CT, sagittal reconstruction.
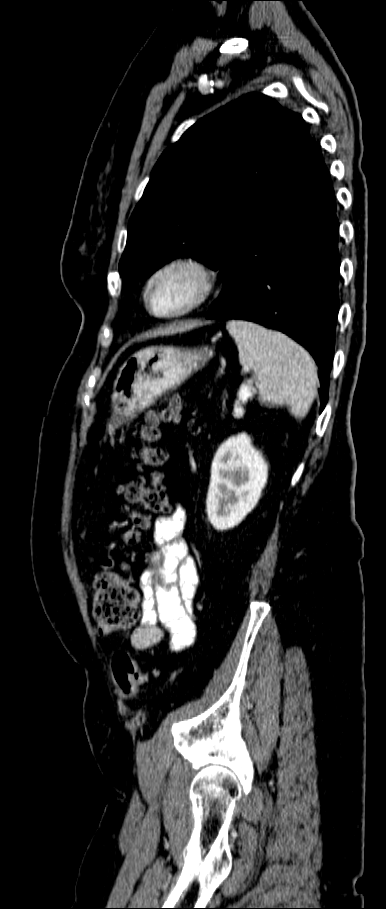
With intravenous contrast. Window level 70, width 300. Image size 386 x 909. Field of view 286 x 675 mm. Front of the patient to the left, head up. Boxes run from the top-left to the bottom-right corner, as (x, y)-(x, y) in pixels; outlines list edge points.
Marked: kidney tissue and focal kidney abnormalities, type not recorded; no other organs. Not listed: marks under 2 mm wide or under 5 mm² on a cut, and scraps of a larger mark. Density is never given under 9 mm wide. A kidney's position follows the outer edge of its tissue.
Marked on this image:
The left renal parenchyma is at (204, 433)-(270, 534).
The left kidney shows no marked abnormality here.